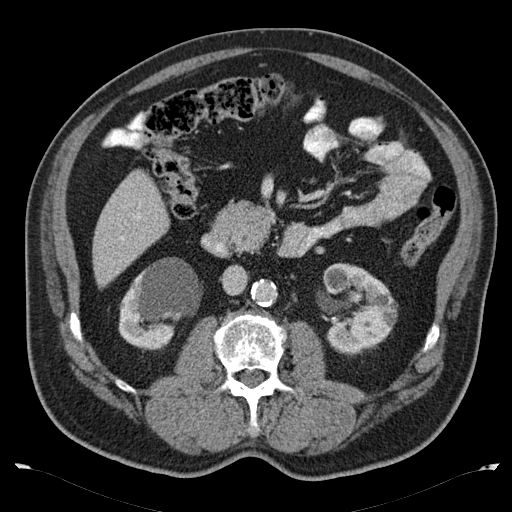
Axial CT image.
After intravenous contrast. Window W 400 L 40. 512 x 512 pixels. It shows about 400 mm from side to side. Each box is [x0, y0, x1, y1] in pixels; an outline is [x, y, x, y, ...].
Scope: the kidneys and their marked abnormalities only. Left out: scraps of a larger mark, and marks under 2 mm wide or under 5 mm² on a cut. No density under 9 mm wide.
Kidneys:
Right kidney tissue: outline [142, 272, 144, 273, 142, 277, 141, 291, 139, 296, 139, 310, 144, 316, 148, 318, 148, 321, 142, 321, 139, 324, 140, 325, 143, 328, 173, 328, 172, 336, 168, 342, 162, 348, 159, 348, 157, 350, 145, 350, 129, 342, 121, 334, 119, 335, 120, 310, 123, 309, 125, 306, 125, 304, 123, 303, 124, 297, 130, 288, 134, 288, 135, 290, 136, 288, 137, 284, 135, 280]. Left kidney tissue: outline [339, 263, 356, 267, 368, 272, 376, 279, 378, 279, 388, 289, 393, 301, 389, 306, 392, 311, 386, 312, 382, 318, 382, 320, 389, 327, 392, 327, 389, 336, 380, 344, 362, 350, 362, 349, 359, 353, 342, 352, 332, 346, 327, 339, 327, 333, 335, 324, 345, 324, 346, 327, 349, 327, 352, 325, 367, 305, 366, 296, 363, 293, 361, 293, 358, 290, 353, 290, 349, 288, 342, 290, 347, 280, 346, 272, 340, 267, 331, 268, 331, 265], at the level of its middle third.
- 6 by 4 mm focal abnormality of the right kidney, anterolateral part, at [119, 302, 126, 311].
- The right kidney has a focal abnormality of 6 by 4 mm, anterior part, at [130, 281, 138, 291].
- Focal abnormality of the right kidney, anteromedial part, 54 by 44 mm, outline [170, 257, 182, 259, 191, 266, 197, 274, 198, 290, 192, 303, 187, 309, 180, 312, 170, 312, 162, 321, 153, 321, 143, 316, 139, 311, 139, 295, 141, 290, 142, 276, 148, 267, 156, 261]; mean about 10 HU, near water density.
- Focal abnormality of the left kidney, anteromedial part, 18 by 17 mm, at [324, 266, 348, 291]; mean about 10 HU, darker than the nearby kidney tissue (about 95 HU).
- The left kidney has a focal abnormality of 6 by 5 mm, posterolateral part, at [363, 320, 372, 329].
- Focal abnormality of the left kidney, 12 by 9 mm, at [372, 293, 390, 307]; attenuation near 15 HU, close to water in density.
- Focal abnormality of the left kidney, at [381, 310, 398, 328]; only its edge is cut here.
- 8 by 6 mm focal abnormality of the left kidney, at [388, 300, 400, 310].